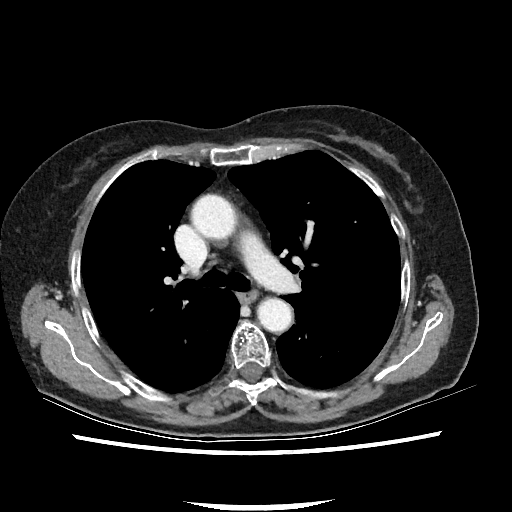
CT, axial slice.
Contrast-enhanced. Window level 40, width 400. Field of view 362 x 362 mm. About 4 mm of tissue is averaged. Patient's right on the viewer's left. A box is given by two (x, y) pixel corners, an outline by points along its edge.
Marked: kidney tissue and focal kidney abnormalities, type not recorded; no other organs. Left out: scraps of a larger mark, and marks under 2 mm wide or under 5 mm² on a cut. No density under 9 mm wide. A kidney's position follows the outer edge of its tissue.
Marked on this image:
No kidney is on this slice, which lies roughly 17 cm above the level of the kidneys.